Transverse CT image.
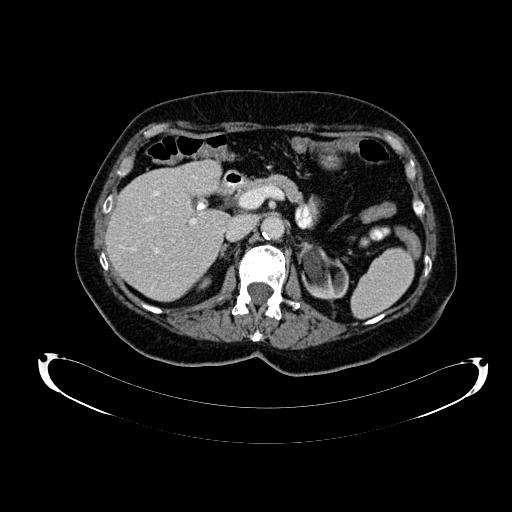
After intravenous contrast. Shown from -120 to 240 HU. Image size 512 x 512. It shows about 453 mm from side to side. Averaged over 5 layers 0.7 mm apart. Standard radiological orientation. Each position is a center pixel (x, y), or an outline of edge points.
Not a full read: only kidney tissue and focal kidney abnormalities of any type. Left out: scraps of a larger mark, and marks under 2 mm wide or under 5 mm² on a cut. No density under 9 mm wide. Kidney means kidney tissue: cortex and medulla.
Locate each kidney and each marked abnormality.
Right kidney tissue: outline (207, 276) (211, 277) (210, 285) (206, 289) (201, 290) (198, 292) (196, 290) (197, 284) (199, 283) (201, 279), cut through its upper pole. Left kidney tissue: outline (337, 261) (345, 267) (349, 275) (349, 282) (345, 293) (341, 297) (335, 300) (325, 300) (321, 298) (314, 297) (311, 295) (307, 291) (303, 284) (301, 279) (301, 270) (304, 270) (306, 278) (311, 285) (318, 289) (328, 290) (332, 287) (338, 285) (344, 279) (344, 273) (337, 264), cut through its mid portion.
No focal abnormality is marked in either kidney on this image.